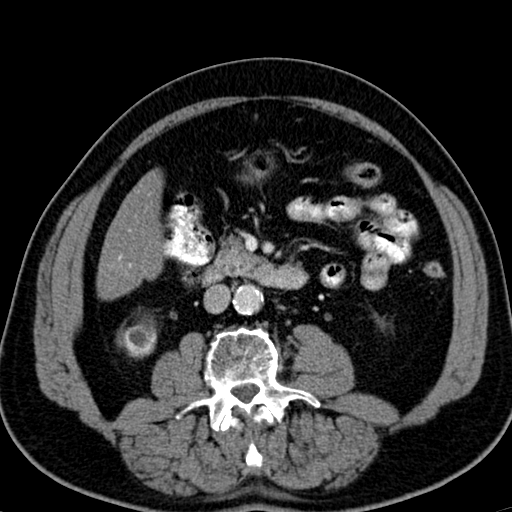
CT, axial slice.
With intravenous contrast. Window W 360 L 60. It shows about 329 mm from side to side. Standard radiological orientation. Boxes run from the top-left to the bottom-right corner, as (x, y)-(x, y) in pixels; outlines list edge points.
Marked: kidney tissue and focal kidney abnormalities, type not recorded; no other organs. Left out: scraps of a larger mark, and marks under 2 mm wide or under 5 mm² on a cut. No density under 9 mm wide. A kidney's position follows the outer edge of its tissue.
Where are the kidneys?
Right kidney tissue: outline (130, 330) (129, 335) (129, 337) (131, 339) (130, 341) (133, 342) (139, 348) (145, 347) (152, 340) (151, 339) (153, 339) (154, 336) (156, 336) (157, 340) (154, 343) (152, 350) (146, 354) (133, 354) (131, 353) (124, 344) (124, 339) (123, 338) (124, 334); the slice crosses its lower third. The left kidney ends at about this level.
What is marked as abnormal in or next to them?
- Focal abnormality of the right kidney, 22 mm, at (128, 313)-(157, 349); about 20 HU inside, hypodense to the adjacent parenchyma (100 HU).